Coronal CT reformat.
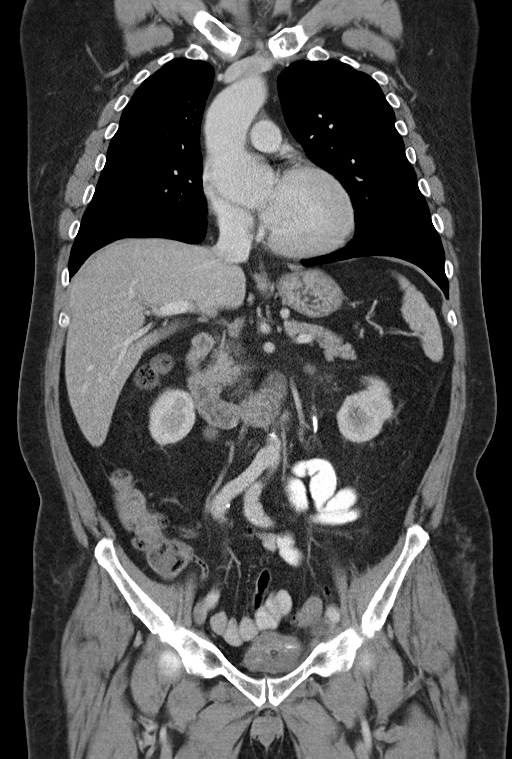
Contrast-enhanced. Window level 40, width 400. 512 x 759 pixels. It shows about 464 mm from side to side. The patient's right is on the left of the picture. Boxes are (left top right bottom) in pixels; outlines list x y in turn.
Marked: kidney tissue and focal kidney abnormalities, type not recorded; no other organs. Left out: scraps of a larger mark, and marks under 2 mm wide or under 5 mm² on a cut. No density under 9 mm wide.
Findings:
The right renal parenchyma is at (147 386 198 446). The left renal parenchyma is at (335 375 394 444).
No focal abnormality is marked in either kidney on this image.